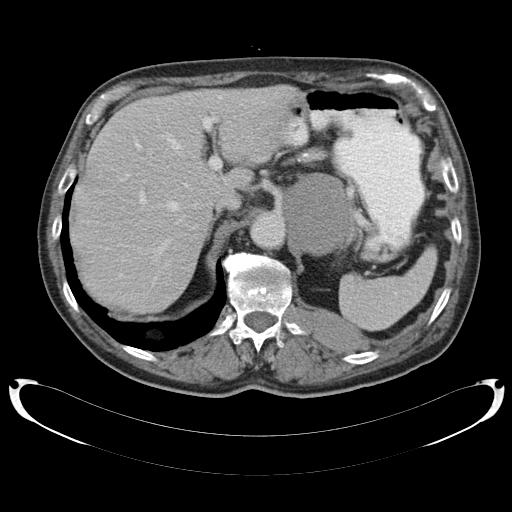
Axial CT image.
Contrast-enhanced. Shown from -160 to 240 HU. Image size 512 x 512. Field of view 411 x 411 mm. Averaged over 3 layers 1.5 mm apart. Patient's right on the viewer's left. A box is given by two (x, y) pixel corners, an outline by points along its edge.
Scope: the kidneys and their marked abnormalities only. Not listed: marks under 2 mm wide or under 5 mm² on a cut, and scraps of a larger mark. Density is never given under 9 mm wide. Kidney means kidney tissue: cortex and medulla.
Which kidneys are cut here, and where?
This slice is less than 3 cm above the level of the kidneys and shows no kidney.
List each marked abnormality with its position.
None.